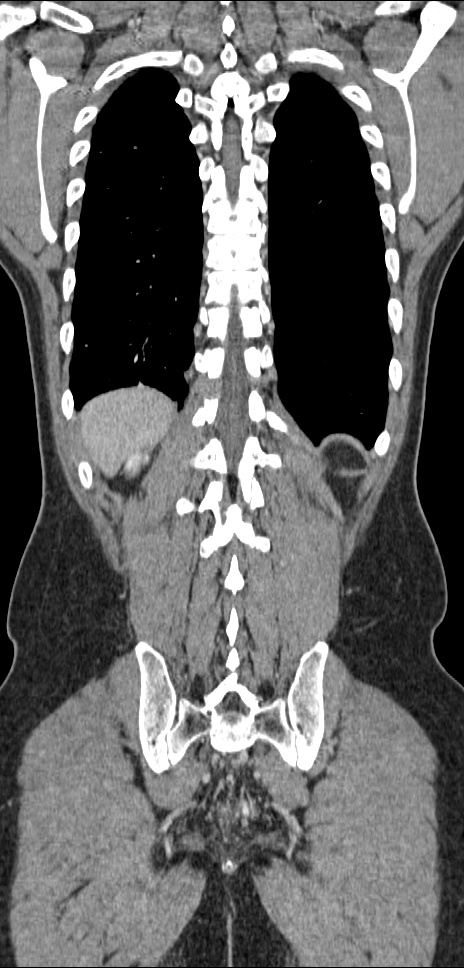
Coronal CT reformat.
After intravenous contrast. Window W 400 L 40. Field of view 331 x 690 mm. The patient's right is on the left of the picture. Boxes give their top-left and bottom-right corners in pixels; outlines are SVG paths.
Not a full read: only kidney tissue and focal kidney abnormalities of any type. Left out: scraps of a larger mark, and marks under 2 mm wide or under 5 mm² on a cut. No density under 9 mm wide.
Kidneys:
Right kidney tissue: x1=123 y1=450 x2=154 y2=475. The left kidney is not seen on this cut.
No lesion is recorded in the right kidney on this cut.